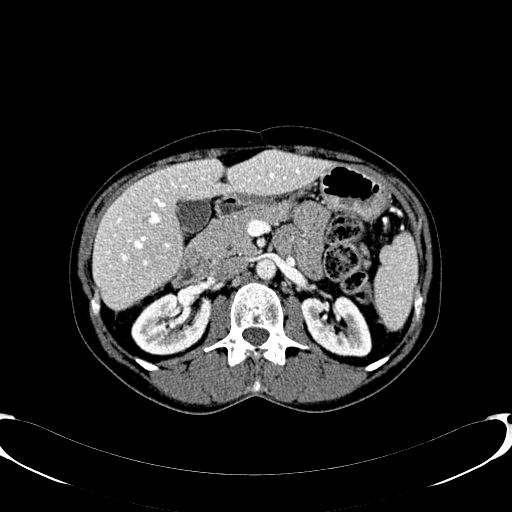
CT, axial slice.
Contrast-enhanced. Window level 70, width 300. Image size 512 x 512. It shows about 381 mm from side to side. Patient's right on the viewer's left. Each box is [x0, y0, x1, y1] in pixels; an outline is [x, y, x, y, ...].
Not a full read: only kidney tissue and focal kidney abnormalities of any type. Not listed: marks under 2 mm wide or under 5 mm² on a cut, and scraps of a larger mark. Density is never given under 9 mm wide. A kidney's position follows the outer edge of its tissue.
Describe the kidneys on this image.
Right kidney [129, 292, 213, 357], at the level of its middle third. Left kidney tissue: [300, 296, 373, 359].
No focal abnormality is marked in either kidney on this image.